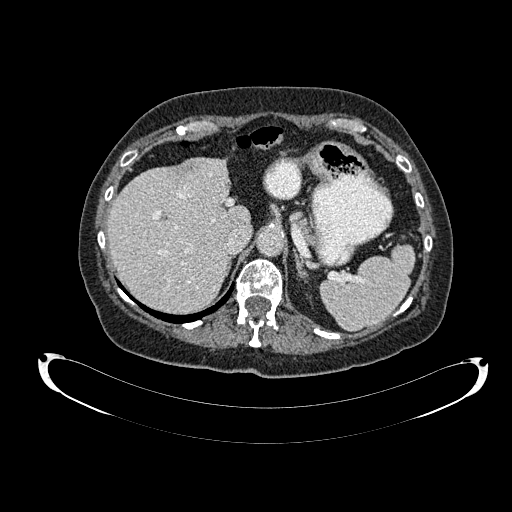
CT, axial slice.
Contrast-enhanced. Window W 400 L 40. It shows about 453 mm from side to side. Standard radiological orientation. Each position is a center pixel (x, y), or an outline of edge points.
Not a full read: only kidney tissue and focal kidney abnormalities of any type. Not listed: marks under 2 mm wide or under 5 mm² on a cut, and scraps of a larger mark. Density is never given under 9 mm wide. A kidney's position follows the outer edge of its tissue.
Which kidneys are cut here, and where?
No kidney is on this slice, which lies less than 3 cm above the level of the kidneys.
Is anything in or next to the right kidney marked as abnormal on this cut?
No.
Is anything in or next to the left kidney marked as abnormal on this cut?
No.